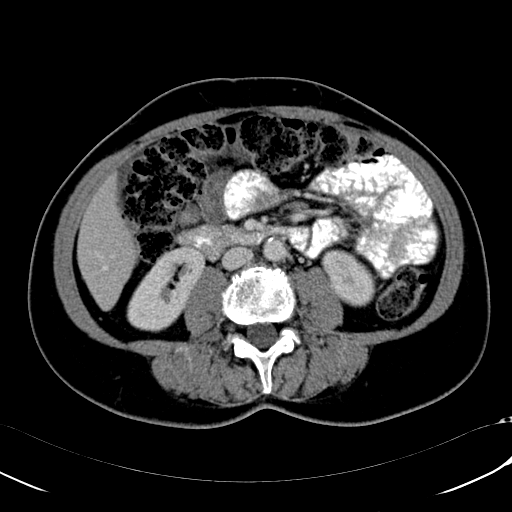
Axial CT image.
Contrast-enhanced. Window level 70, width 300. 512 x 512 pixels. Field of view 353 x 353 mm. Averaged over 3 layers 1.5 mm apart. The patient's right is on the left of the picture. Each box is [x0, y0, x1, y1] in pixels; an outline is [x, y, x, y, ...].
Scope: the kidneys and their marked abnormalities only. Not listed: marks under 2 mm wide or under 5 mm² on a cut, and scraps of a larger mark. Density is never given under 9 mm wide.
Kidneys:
Right kidney tissue: [127, 246, 207, 333], cut through its lower third. Left kidney [321, 249, 376, 307], cut through its lower third.
No focal abnormality is marked in either kidney on this image.